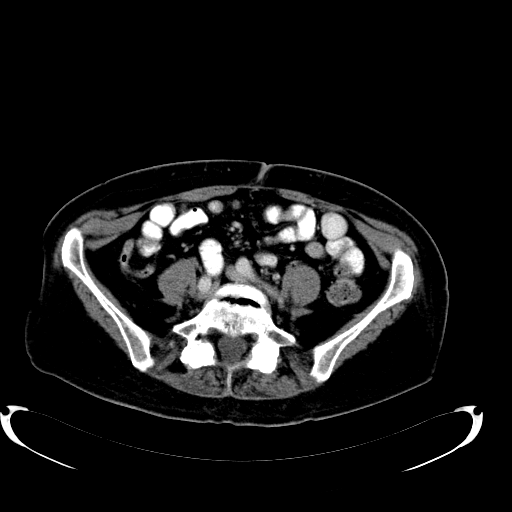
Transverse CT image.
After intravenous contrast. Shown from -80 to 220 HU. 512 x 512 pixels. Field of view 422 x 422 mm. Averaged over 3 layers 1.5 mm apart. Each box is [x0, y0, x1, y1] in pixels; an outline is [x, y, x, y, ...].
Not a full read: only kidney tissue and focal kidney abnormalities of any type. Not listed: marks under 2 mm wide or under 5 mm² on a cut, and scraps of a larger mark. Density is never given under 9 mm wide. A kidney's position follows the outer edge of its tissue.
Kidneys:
This slice is roughly 6 cm below the level of the kidneys and shows no kidney.